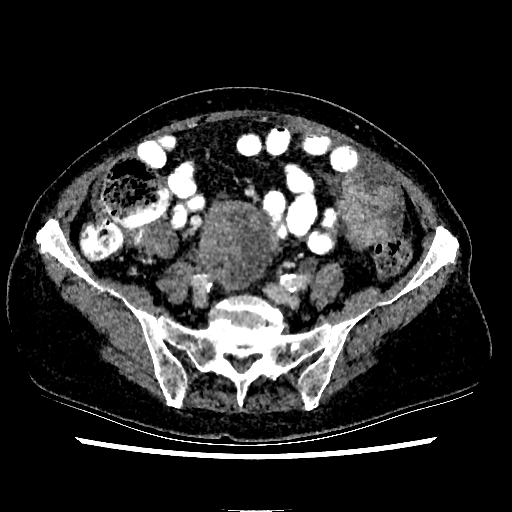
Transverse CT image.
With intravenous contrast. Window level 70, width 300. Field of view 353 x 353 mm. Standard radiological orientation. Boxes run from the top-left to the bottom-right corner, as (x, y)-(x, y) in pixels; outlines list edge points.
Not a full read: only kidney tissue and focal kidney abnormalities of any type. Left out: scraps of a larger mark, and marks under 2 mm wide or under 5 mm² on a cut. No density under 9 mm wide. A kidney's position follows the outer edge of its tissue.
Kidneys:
The slice lies below the level of the kidneys, by about 6 cm; no kidney tissue is cut.